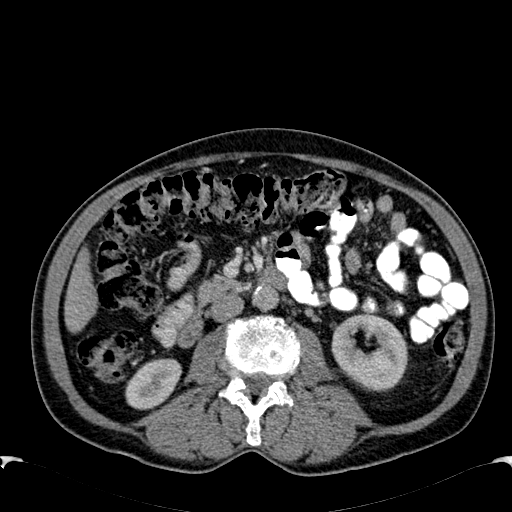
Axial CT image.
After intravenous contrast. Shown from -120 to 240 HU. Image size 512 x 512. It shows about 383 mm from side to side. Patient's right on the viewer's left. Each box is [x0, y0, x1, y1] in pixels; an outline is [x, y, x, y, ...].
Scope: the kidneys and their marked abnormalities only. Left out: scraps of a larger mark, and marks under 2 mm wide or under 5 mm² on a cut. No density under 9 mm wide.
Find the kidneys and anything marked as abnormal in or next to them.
Right kidney [124, 357, 184, 411], at the level of its lower third. Left kidney [330, 313, 409, 392].
No abnormality is recorded in either kidney on this cut.